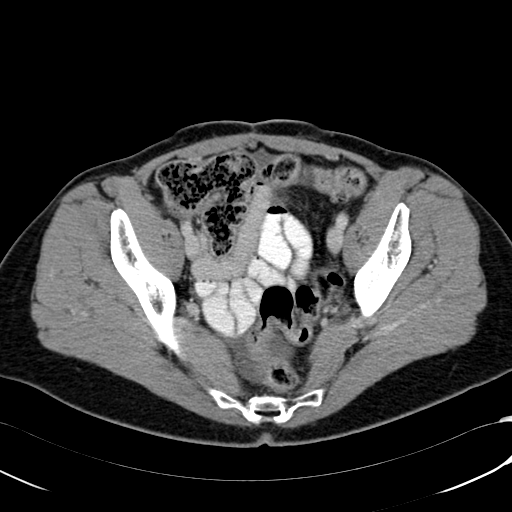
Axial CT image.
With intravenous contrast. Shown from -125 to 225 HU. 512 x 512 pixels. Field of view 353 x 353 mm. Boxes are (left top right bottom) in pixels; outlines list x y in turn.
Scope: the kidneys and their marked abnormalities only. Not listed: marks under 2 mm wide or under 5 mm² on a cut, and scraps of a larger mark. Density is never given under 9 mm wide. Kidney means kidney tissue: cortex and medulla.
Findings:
No kidney is on this slice, which lies about 12 cm below the level of the kidneys.